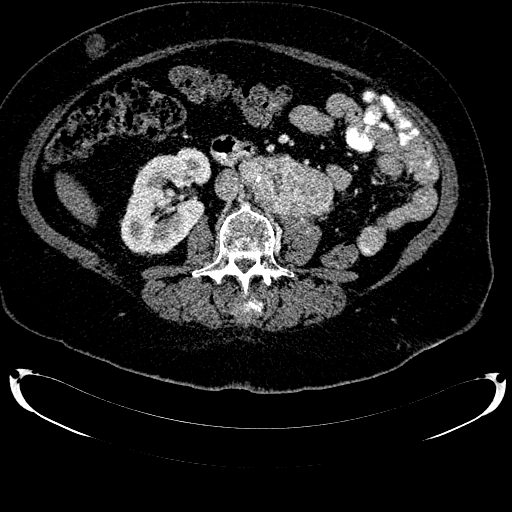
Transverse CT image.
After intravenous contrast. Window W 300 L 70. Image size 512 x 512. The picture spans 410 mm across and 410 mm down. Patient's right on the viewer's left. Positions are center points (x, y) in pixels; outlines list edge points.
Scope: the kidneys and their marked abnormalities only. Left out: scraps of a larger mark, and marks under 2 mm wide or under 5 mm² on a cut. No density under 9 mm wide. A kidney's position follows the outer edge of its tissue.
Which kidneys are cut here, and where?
Right kidney tissue: outline (184, 149) (198, 151) (205, 156) (211, 170) (211, 177) (209, 181) (204, 184) (197, 183) (190, 176) (188, 176) (186, 178) (180, 177) (179, 188) (177, 179) (177, 178) (175, 181) (171, 181) (170, 177) (169, 181) (164, 187) (165, 195) (166, 191) (165, 207) (163, 200) (162, 207) (155, 207) (153, 209) (151, 217) (153, 221) (160, 221) (169, 218) (169, 184) (172, 209) (176, 209) (180, 202) (198, 202) (203, 205) (202, 214) (196, 221) (194, 227) (184, 236) (181, 241) (177, 242) (172, 249) (166, 254) (153, 254) (148, 251) (135, 252) (129, 249) (123, 239) (123, 218) (126, 212) (126, 208) (130, 203) (135, 179) (142, 171) (142, 169) (143, 170) (154, 159) (159, 157) (178, 157) (182, 150). The left renal fossa holds no kidney.
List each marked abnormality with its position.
No focal abnormality is marked in the right kidney on this image.